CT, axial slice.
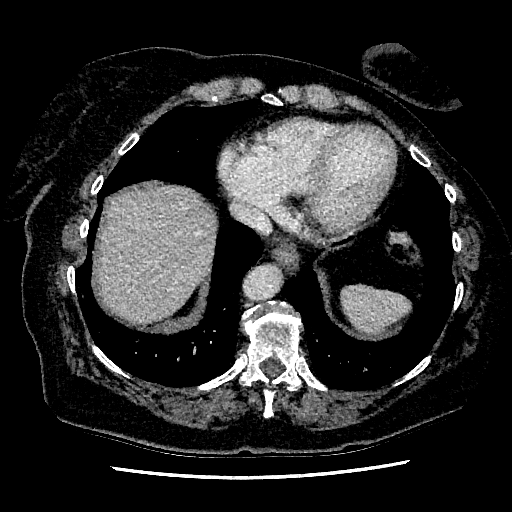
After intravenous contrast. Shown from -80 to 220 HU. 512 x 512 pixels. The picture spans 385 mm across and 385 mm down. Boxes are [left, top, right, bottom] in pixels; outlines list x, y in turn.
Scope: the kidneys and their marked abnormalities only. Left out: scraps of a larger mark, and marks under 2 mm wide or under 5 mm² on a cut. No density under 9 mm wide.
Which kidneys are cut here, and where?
No kidney is on this slice, which lies less than 3 cm above the level of the kidneys.
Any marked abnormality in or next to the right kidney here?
No.
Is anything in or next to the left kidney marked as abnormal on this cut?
No.